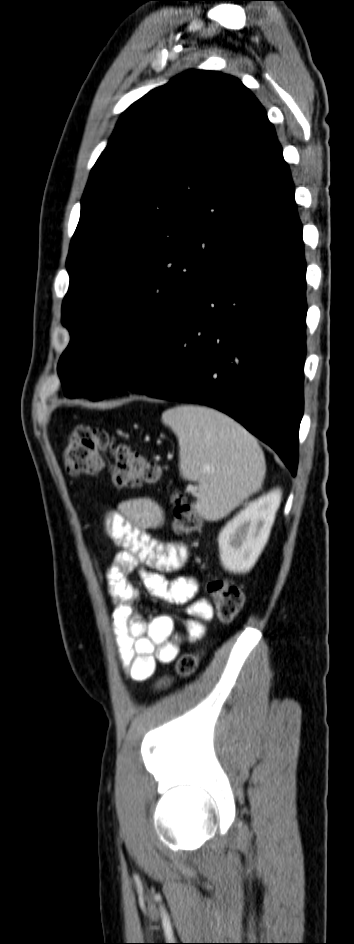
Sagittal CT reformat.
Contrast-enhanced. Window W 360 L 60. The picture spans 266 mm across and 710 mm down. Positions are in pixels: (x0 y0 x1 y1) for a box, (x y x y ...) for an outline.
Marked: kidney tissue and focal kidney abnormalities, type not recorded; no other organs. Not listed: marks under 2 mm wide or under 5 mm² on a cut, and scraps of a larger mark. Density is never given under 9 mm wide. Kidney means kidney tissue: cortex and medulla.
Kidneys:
Left kidney tissue: outline (275 488 281 489 282 493 280 505 273 521 270 538 265 544 255 564 249 571 244 573 231 572 221 564 218 544 219 534 223 528 250 503 256 500 261 495).
No focal abnormality is marked in the left kidney on this image.